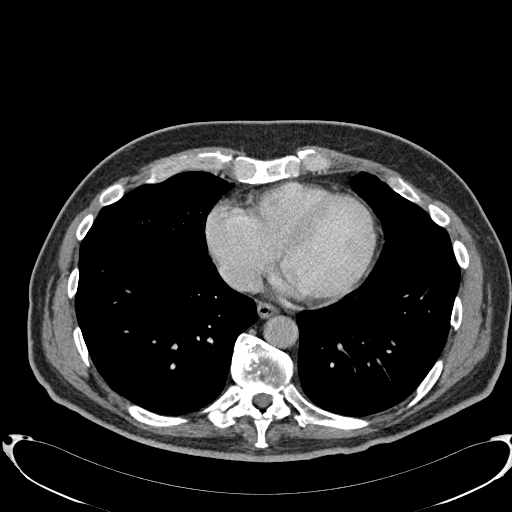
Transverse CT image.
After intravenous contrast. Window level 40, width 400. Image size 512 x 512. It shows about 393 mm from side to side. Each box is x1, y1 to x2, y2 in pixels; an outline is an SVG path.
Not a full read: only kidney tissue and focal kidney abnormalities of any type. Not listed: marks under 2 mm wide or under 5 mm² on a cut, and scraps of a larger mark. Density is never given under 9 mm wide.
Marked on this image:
This slice is roughly 10 cm above the level of the kidneys and shows no kidney.